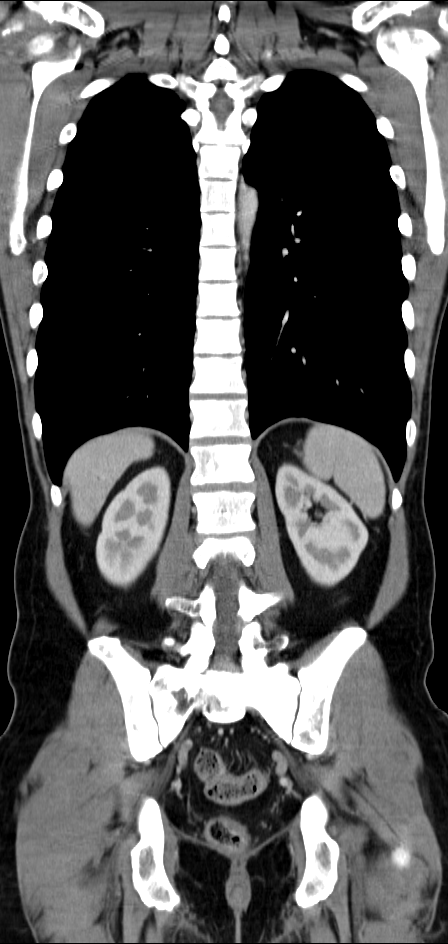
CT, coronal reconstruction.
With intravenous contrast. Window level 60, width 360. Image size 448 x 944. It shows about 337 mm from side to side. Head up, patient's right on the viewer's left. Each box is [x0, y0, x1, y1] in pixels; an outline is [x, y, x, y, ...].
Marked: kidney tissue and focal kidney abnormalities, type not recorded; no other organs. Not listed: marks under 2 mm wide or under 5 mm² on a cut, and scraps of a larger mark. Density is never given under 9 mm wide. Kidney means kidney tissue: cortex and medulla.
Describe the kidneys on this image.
Right kidney [94, 464, 173, 587]. The left renal parenchyma is at [273, 463, 370, 587].
No focal abnormality is marked in either kidney on this image.